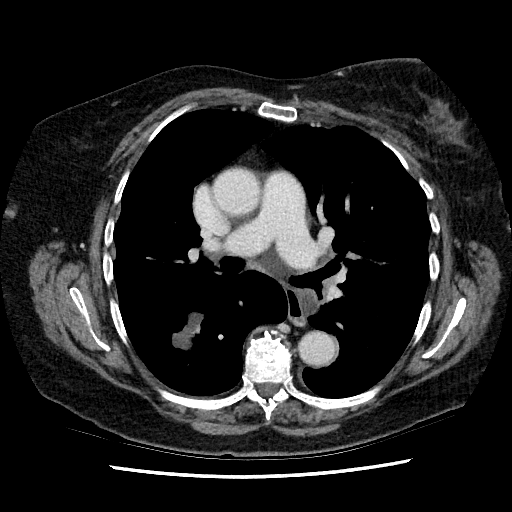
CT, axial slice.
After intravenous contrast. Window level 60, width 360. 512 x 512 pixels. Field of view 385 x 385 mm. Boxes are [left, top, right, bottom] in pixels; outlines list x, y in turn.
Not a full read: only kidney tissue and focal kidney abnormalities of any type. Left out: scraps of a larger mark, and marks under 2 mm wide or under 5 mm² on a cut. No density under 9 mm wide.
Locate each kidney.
This slice is about 10 cm above the level of the kidneys and shows no kidney.
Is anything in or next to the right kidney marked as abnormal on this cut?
No.
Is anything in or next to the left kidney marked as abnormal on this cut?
No.